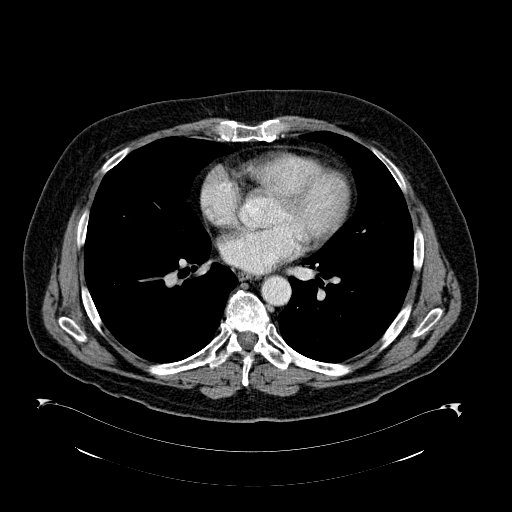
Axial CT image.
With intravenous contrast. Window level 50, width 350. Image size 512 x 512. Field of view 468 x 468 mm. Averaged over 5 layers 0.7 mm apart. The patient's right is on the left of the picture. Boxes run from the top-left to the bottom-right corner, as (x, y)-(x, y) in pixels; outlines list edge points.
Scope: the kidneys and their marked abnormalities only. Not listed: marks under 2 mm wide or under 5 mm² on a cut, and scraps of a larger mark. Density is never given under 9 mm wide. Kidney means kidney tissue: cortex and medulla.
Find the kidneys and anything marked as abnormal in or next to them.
This slice is about 11 cm above the level of the kidneys and shows no kidney.